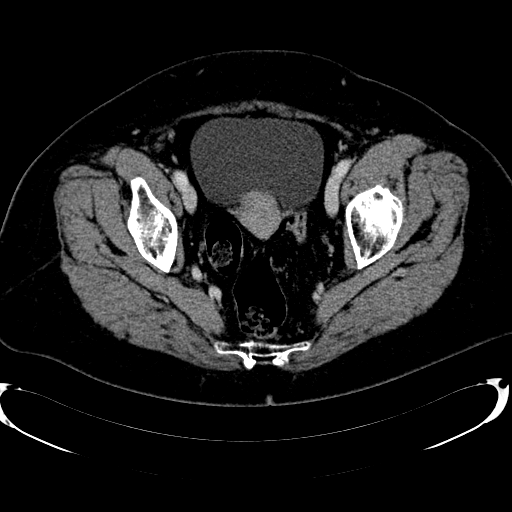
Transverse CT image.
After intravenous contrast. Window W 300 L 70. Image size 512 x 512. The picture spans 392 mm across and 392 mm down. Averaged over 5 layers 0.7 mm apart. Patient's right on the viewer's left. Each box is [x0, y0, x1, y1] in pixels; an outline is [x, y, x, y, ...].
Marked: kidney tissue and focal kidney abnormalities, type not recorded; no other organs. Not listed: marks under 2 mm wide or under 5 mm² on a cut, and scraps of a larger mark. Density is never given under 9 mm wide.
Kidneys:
No kidney is on this slice, which lies roughly 13 cm below the level of the kidneys.